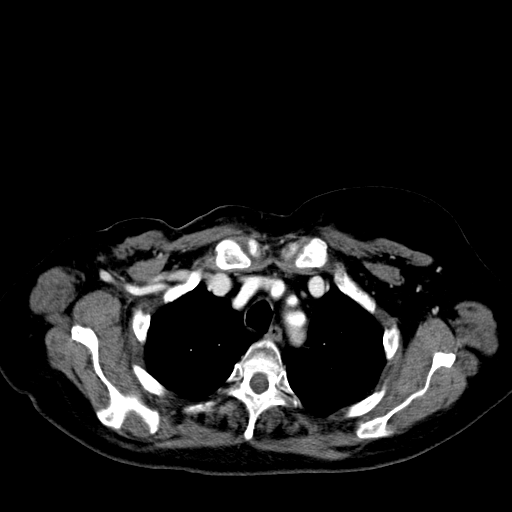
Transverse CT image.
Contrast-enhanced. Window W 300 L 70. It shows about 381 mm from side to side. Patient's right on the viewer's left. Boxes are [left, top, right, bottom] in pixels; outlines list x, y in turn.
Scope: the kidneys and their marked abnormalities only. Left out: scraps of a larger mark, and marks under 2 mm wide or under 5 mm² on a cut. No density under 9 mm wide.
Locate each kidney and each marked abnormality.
The slice lies above the level of the kidneys, by roughly 17 cm; no kidney tissue is cut.